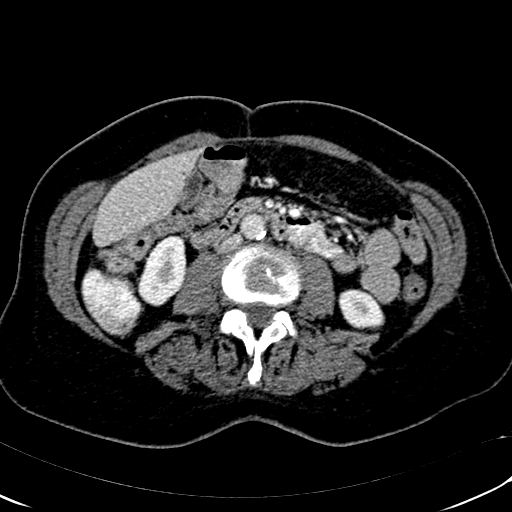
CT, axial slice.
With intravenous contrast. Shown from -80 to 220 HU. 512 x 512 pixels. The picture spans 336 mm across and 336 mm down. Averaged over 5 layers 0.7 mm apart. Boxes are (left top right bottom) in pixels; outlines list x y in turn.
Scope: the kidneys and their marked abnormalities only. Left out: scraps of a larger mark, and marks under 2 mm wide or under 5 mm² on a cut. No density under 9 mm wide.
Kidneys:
The right renal parenchyma is at (137 234 188 310), cut through its lower third. Left kidney (337 288 387 330), at the level of its lower third.
No lesion is recorded in either kidney on this cut.